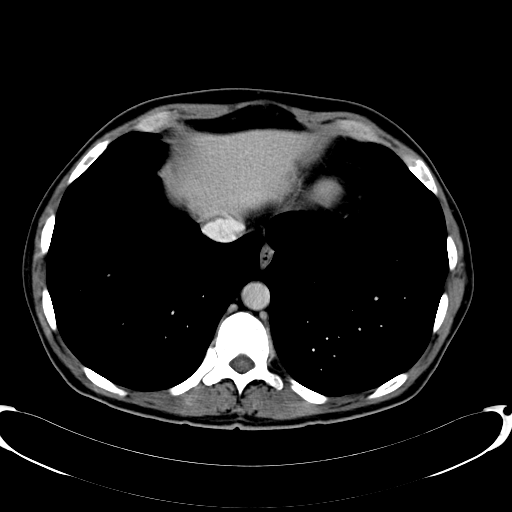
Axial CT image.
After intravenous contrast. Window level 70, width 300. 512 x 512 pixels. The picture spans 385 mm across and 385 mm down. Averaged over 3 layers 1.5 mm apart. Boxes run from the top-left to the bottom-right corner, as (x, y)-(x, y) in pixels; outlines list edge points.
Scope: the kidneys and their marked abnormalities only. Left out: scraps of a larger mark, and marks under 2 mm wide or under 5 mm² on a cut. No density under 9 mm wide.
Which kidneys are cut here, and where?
No kidney is on this slice, which lies about 6 cm above the level of the kidneys.
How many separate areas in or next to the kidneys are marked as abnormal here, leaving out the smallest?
None.